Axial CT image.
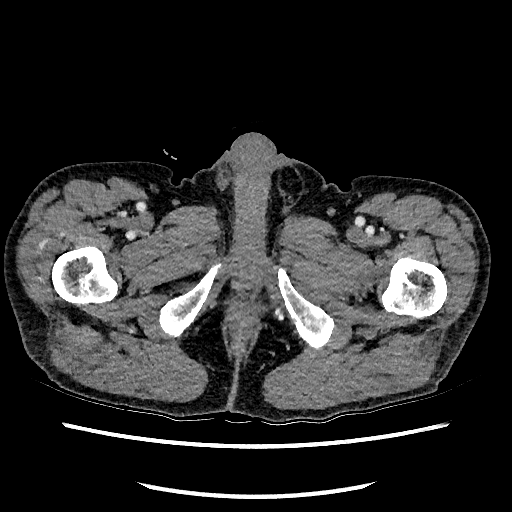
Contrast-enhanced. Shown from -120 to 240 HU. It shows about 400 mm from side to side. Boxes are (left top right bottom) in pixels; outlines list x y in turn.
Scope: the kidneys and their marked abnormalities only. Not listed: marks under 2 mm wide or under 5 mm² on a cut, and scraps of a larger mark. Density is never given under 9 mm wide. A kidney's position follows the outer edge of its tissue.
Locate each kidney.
This slice is roughly 24 cm below the level of the kidneys and shows no kidney.
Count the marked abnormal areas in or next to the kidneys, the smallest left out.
None.